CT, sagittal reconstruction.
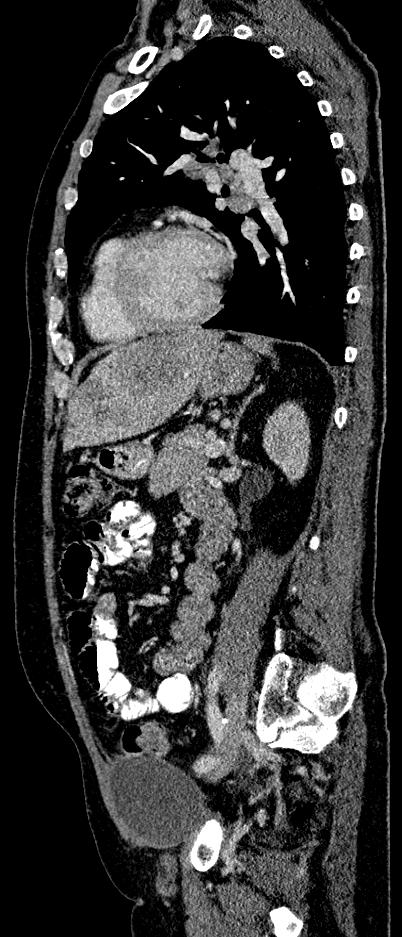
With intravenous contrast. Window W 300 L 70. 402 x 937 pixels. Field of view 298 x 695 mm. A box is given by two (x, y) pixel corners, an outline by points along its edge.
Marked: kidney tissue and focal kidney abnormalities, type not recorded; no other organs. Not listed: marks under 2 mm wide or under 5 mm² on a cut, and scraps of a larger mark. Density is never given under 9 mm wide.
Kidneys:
Left kidney tissue: outline (284, 403) (296, 404) (306, 412) (306, 430) (310, 435) (310, 445) (312, 447) (306, 469) (302, 477) (299, 478) (296, 482) (289, 481) (276, 463) (264, 451) (263, 445) (262, 436) (267, 423) (273, 413).
No focal abnormality is marked in the left kidney on this image.